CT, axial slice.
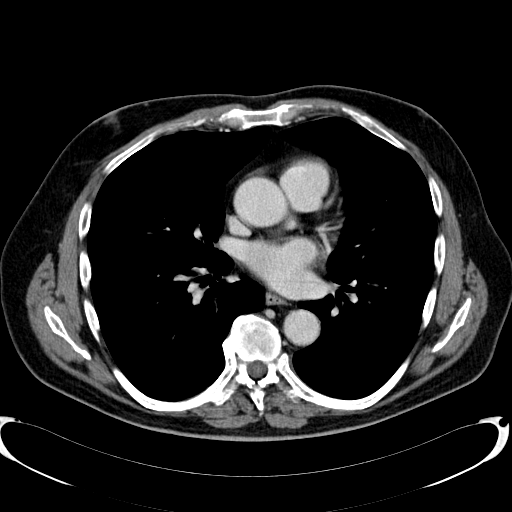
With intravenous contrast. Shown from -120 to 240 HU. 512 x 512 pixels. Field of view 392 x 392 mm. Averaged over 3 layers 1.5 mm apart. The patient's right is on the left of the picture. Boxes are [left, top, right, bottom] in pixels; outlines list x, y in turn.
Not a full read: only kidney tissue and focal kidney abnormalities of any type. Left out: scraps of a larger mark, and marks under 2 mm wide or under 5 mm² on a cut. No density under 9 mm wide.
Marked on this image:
The slice lies above the level of the kidneys, by about 13 cm; no kidney tissue is cut.